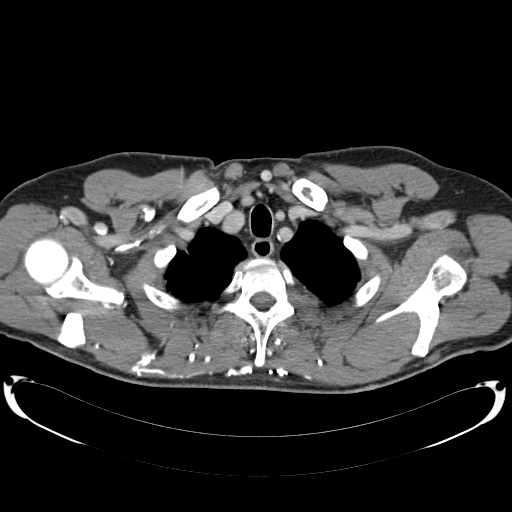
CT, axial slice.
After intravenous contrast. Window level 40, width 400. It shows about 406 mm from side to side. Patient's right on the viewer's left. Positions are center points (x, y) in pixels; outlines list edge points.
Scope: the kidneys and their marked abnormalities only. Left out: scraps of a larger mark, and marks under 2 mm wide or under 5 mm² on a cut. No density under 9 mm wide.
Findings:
No kidney is on this slice, which lies roughly 28 cm above the level of the kidneys.